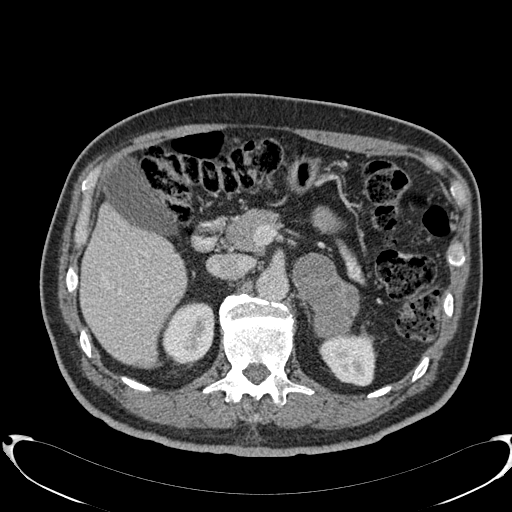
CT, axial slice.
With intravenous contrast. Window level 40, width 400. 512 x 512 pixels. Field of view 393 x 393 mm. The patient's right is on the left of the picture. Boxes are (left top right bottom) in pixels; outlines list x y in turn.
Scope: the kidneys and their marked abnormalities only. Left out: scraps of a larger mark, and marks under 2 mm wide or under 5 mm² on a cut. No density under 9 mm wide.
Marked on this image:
The right renal parenchyma is at (162 302 216 364), at the level of its upper third. Left kidney (317 334 377 388); the slice crosses its upper third.
No focal abnormality is marked in either kidney on this image.